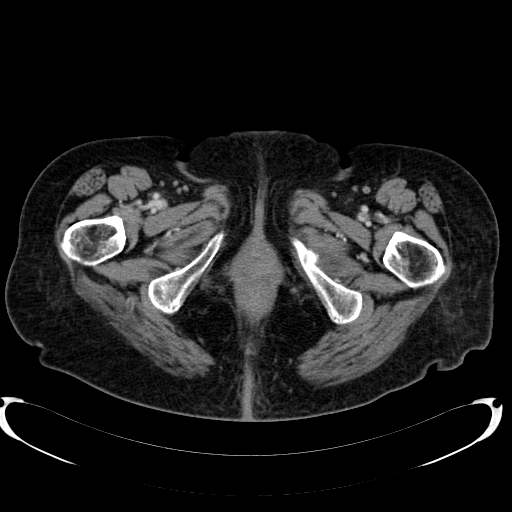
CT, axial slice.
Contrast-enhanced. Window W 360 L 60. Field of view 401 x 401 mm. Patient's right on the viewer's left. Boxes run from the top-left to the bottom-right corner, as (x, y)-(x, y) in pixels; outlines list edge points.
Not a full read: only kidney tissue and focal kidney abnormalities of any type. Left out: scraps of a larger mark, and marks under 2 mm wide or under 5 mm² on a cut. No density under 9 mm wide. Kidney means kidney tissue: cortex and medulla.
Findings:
No kidney is on this slice, which lies roughly 19 cm below the level of the kidneys.